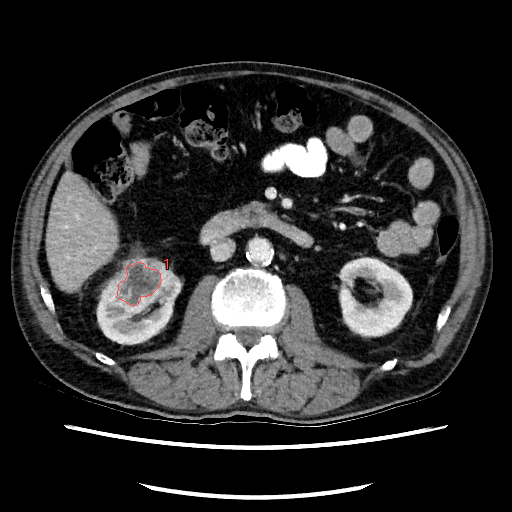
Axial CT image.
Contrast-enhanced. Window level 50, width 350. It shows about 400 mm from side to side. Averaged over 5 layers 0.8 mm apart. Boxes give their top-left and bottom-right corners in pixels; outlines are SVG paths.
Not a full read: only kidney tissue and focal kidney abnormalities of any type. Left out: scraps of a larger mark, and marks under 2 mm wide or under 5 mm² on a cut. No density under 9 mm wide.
Right kidney tissue: x1=95 y1=256 x2=183 y2=346. Left kidney x1=337 y1=255 x2=414 y2=339.
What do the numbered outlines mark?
1. 37 by 28 mm lesion of the right kidney, anterior part, mean about 35 HU, lower than the kidney tissue beside it (about 120 HU).